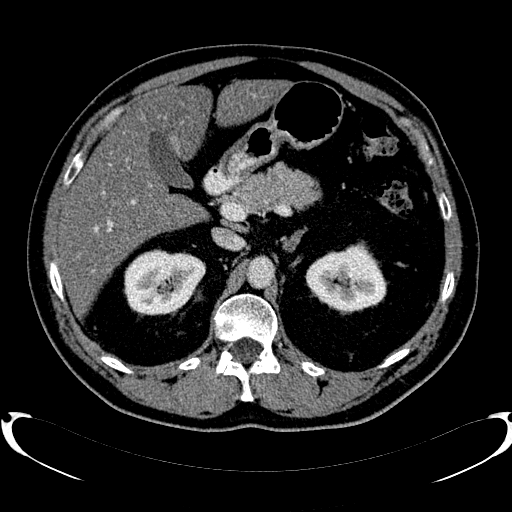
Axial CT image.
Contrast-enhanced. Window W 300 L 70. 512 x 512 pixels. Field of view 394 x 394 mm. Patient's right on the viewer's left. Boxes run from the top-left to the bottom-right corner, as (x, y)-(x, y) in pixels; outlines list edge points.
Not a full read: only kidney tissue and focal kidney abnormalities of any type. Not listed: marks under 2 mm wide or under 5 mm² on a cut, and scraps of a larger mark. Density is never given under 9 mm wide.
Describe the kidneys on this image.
Right kidney tissue: (122, 248)-(208, 316), at the level of its upper pole. Left kidney (305, 244)-(388, 313), cut through its upper pole.
No focal abnormality is recorded in either kidney on this cut.